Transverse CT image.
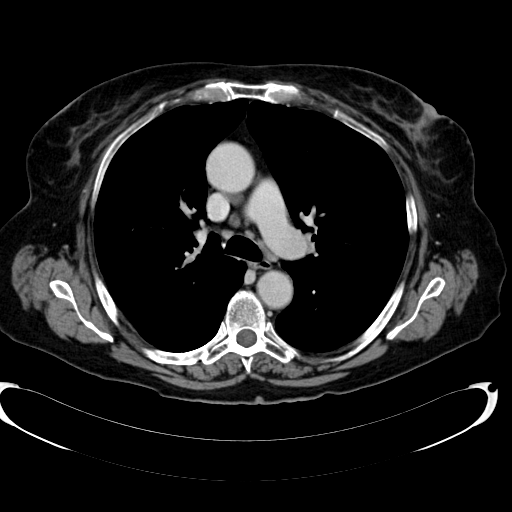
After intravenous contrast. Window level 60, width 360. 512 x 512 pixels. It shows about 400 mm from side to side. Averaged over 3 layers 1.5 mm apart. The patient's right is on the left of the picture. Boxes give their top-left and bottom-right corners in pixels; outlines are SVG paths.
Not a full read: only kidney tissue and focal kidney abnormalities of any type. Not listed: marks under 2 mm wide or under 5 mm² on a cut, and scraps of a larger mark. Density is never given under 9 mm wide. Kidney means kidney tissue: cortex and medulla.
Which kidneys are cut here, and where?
This slice is about 18 cm above the level of the kidneys and shows no kidney.
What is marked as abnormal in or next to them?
None.